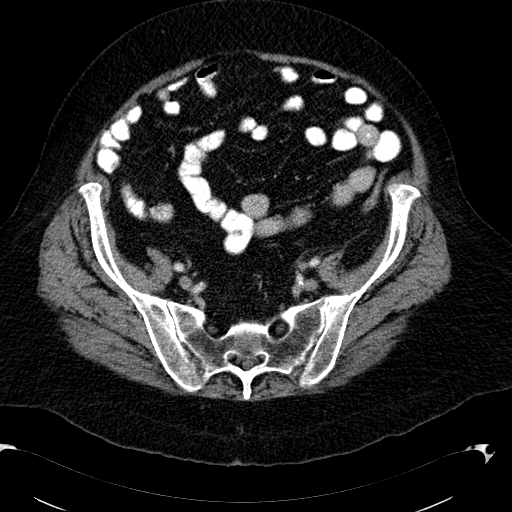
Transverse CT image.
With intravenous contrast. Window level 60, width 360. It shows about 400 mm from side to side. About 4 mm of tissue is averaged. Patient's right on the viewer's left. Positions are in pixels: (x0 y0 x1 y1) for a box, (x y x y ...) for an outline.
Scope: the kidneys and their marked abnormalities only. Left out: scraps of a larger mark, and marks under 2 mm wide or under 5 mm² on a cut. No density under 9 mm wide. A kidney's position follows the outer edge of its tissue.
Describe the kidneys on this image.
This slice is roughly 9 cm below the level of the kidneys and shows no kidney.